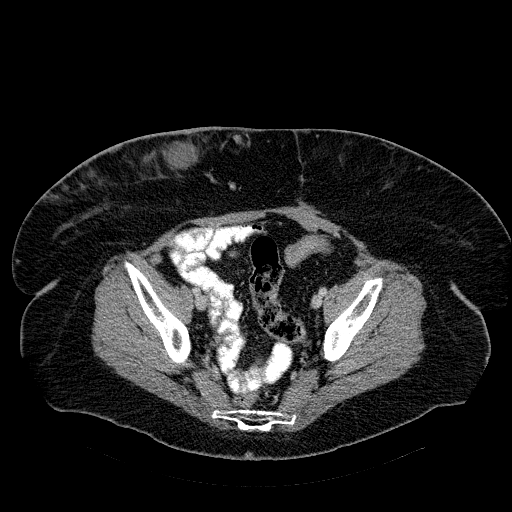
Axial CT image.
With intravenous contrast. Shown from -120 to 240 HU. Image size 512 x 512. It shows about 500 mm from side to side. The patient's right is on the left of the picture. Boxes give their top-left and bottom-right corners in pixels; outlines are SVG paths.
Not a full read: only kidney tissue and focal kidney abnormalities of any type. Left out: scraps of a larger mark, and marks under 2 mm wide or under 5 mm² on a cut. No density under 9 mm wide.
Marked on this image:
No kidney is on this slice, which lies about 15 cm below the level of the kidneys.